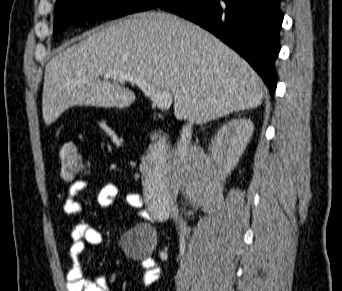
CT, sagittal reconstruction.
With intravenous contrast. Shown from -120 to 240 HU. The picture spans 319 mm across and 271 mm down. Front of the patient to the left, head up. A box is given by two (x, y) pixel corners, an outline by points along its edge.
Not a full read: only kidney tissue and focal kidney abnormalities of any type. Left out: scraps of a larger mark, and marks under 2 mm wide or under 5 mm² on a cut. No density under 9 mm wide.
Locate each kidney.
Right kidney tissue: in four parts, (173, 167)-(188, 181), (176, 178)-(189, 199), outline (221, 197) (223, 197) (224, 203) (215, 211) (210, 213) (203, 208) (203, 206) (207, 206) (209, 203) (213, 204) (218, 201) and outline (233, 119) (244, 119) (246, 121) (251, 122) (252, 132) (245, 144) (237, 163) (226, 176) (222, 188) (220, 175) (212, 165) (216, 164) (213, 155) (213, 143) (215, 136) (219, 130) (227, 122).
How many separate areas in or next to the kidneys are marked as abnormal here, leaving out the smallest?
One.
- The right kidney has a focal lesion of 59 mm, anterior part, outline (193, 147) (204, 147) (202, 148) (201, 149) (205, 151) (212, 165) (219, 172) (222, 187) (220, 200) (214, 204) (210, 203) (208, 206) (203, 206) (200, 211) (193, 206) (189, 206) (188, 204) (187, 194) (185, 189) (186, 188) (184, 186) (186, 182) (184, 180) (178, 180) (184, 178) (184, 170) (176, 169) (182, 162) (181, 160) (184, 158) (183, 156) (187, 156); attenuation near 65 HU, close to the kidney tissue beside it (about 65 HU).